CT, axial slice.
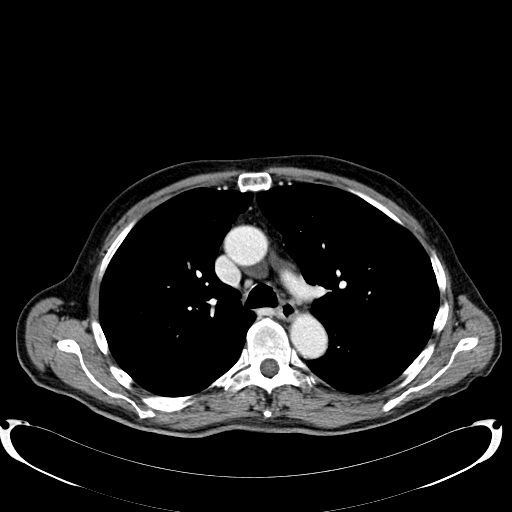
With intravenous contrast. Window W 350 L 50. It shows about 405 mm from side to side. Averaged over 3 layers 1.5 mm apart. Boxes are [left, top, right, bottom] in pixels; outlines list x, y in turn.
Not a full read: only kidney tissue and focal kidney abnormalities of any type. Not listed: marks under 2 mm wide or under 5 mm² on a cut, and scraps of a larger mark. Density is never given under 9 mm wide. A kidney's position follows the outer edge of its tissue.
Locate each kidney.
This slice is about 19 cm above the level of the kidney and shows no kidney.
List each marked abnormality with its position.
None.